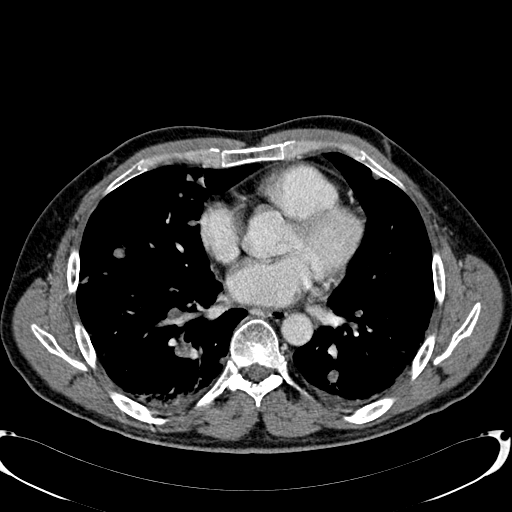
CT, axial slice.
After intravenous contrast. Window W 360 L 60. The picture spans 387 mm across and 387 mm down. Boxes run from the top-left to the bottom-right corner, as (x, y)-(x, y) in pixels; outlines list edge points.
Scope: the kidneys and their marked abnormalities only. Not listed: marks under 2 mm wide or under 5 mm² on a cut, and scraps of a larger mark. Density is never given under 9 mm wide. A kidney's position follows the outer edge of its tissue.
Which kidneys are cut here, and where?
No kidney is on this slice, which lies roughly 10 cm above the level of the kidney.
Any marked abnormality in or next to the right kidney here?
No.
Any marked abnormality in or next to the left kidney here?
No.